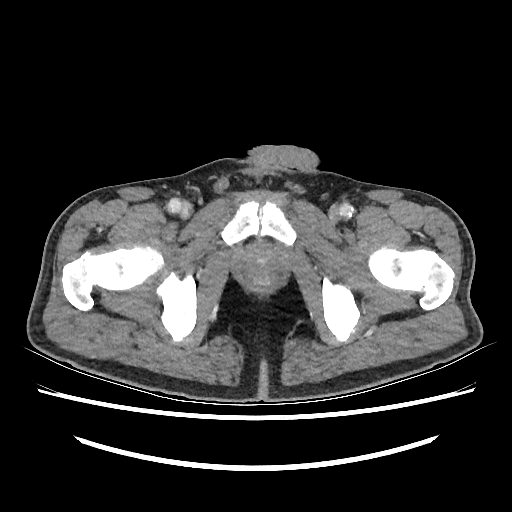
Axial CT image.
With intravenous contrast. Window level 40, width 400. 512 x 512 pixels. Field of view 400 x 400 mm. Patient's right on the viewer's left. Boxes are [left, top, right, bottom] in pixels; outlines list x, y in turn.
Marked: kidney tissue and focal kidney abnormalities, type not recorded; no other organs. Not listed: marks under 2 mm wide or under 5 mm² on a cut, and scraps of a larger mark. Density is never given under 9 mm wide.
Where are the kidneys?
No kidney is on this slice, which lies roughly 19 cm below the level of the kidneys.
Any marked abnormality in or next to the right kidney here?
No.
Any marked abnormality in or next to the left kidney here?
No.